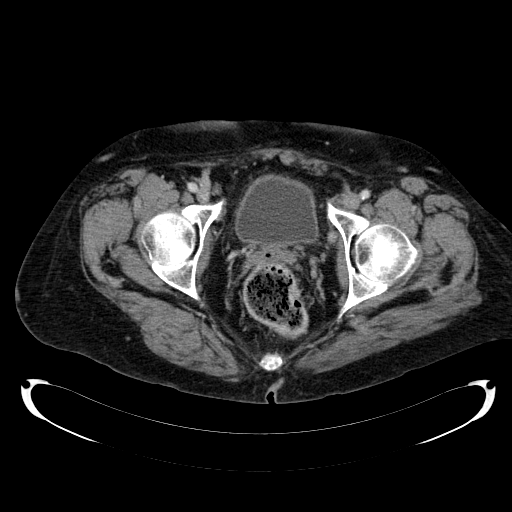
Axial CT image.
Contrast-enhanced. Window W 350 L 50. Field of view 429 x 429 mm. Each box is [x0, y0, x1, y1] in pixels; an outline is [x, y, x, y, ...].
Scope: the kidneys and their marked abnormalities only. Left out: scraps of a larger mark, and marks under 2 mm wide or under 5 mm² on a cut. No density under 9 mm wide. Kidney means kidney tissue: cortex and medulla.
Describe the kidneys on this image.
This slice is roughly 16 cm below the level of the kidney and shows no kidney.